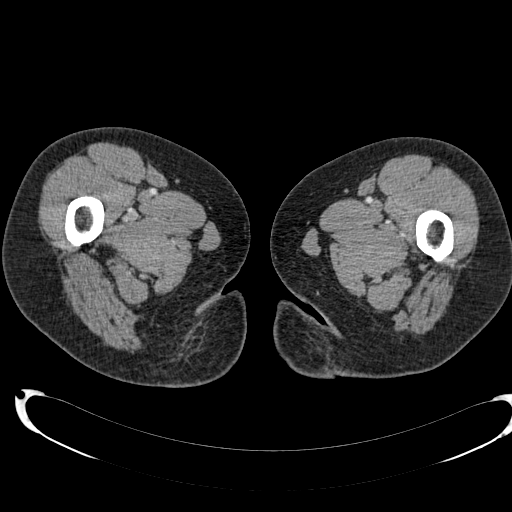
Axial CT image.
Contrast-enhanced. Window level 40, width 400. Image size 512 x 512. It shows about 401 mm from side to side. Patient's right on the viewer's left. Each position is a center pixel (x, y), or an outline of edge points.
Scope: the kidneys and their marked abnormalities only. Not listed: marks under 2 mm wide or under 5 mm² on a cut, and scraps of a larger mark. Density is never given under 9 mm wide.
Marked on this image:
No kidney is on this slice, which lies about 24 cm below the level of the kidneys.